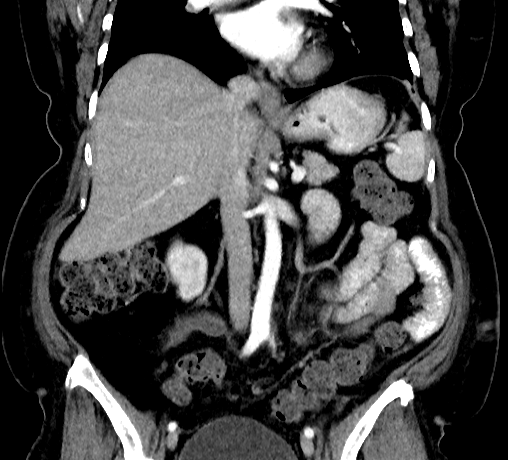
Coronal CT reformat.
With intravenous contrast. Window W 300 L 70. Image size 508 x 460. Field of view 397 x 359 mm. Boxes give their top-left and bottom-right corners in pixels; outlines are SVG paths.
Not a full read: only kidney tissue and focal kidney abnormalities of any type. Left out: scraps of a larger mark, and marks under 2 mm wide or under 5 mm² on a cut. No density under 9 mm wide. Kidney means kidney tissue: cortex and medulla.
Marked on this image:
Right kidney tissue: x1=164 y1=240 x2=209 y2=304. No left kidney on this image.
No focal abnormality is marked in the right kidney on this image.